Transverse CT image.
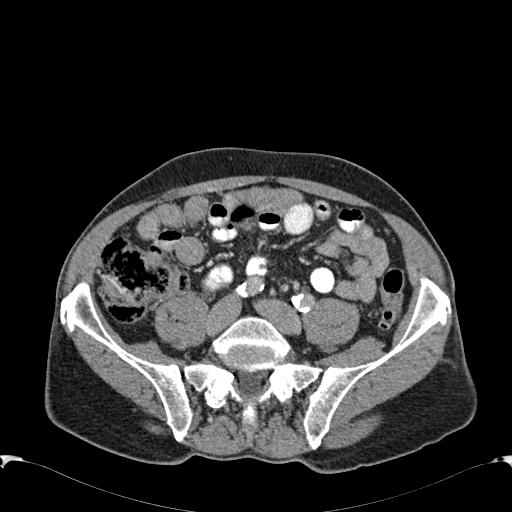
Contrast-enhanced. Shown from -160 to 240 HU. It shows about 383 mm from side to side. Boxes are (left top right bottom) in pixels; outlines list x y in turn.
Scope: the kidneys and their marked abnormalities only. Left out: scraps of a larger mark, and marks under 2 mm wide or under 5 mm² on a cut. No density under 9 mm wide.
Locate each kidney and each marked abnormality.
No kidney is on this slice, which lies about 6 cm below the level of the kidneys.